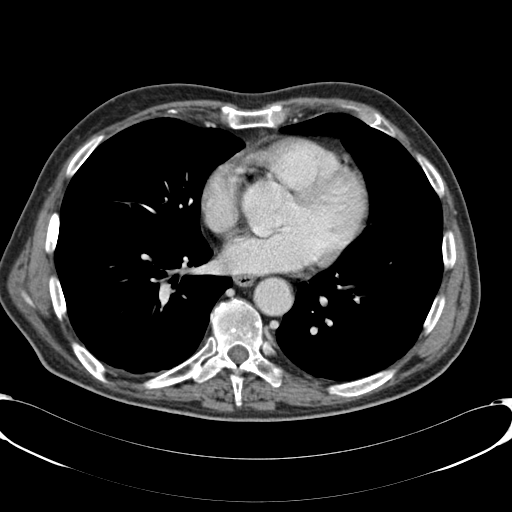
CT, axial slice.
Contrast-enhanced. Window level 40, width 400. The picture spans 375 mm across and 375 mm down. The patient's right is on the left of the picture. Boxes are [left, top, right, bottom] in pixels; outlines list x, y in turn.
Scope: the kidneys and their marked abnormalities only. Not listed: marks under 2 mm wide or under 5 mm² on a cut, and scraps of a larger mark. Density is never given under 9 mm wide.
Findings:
This slice is roughly 11 cm above the level of the kidneys and shows no kidney.